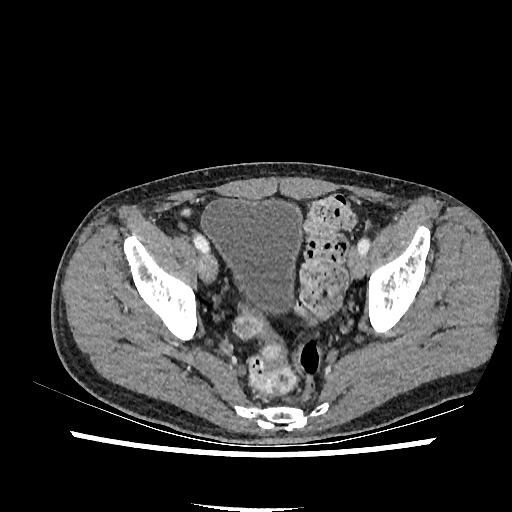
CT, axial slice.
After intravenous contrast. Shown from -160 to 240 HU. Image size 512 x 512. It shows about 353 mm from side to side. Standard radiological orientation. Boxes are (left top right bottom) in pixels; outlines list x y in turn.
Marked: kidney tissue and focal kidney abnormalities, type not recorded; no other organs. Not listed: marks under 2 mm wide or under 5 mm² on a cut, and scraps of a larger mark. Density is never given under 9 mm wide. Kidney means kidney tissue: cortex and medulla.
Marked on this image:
The slice lies below the level of the kidneys, by roughly 14 cm; no kidney tissue is cut.